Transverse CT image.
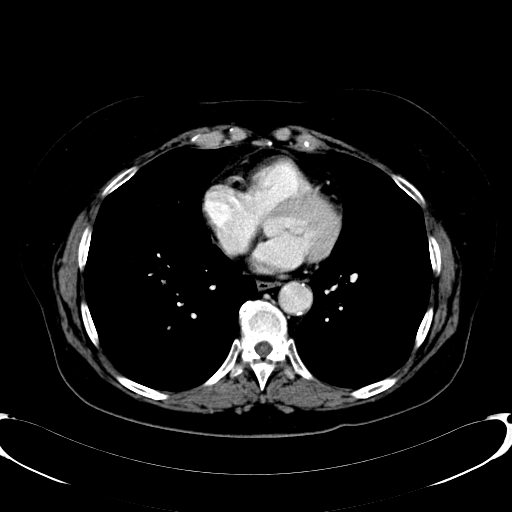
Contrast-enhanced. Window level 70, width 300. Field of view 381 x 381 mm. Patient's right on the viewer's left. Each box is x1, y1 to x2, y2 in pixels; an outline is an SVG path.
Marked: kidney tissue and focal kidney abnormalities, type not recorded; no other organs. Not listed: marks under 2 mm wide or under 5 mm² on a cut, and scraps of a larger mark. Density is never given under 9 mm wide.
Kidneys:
The slice lies above the level of the kidney, by roughly 8 cm; no kidney tissue is cut.